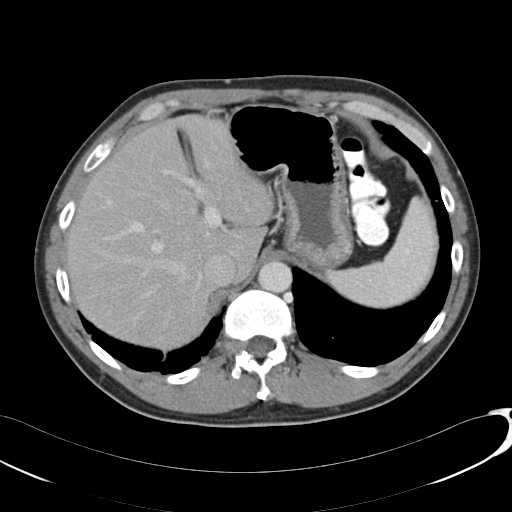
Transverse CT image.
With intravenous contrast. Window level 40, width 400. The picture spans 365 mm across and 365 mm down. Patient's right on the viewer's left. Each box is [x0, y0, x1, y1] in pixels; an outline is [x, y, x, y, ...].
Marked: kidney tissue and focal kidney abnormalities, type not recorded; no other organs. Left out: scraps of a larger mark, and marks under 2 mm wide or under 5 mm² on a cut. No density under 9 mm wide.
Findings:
The slice lies above the level of the kidneys, by less than 3 cm; no kidney tissue is cut.